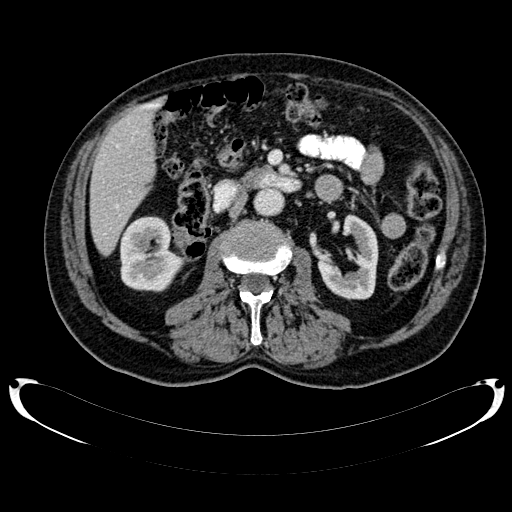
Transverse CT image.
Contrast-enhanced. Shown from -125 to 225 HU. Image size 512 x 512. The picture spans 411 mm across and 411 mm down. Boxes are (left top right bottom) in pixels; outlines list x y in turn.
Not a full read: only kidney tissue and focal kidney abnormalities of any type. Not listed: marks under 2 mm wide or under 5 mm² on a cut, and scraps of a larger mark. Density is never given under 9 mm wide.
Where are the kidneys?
The right renal parenchyma is at (119 215 185 294). Left kidney (316 214 380 301); the slice crosses its middle third.
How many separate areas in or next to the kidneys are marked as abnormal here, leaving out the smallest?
None.
No lesion is recorded in either kidney on this cut.